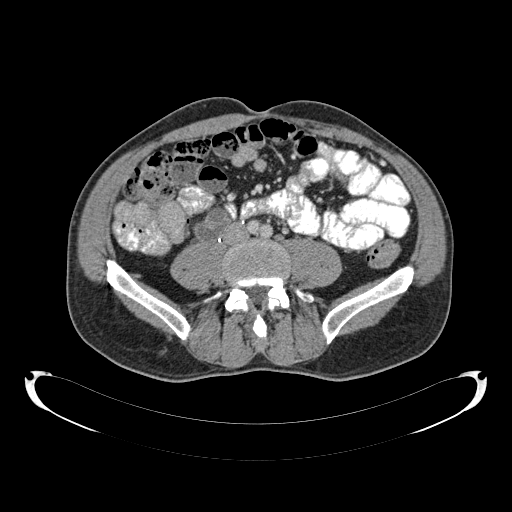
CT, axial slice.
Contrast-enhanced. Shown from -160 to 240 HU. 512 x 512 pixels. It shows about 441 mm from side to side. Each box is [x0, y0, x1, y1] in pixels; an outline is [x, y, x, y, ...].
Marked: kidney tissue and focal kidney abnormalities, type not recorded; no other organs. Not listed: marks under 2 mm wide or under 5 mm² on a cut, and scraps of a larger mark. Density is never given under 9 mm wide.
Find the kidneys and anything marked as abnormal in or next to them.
No kidney is on this slice, which lies less than 3 cm below the level of the kidneys.